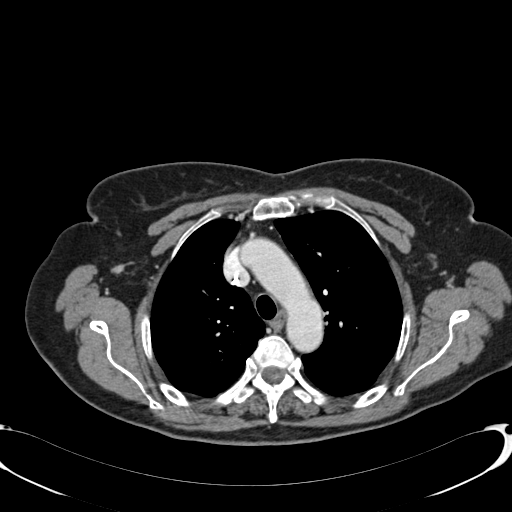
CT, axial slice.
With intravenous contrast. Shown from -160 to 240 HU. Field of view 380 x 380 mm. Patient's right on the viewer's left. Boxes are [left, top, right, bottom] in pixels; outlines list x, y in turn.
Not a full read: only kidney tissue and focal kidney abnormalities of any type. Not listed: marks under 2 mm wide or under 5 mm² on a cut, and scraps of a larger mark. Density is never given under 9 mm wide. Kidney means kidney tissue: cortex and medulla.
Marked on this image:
This slice is roughly 19 cm above the level of the kidneys and shows no kidney.